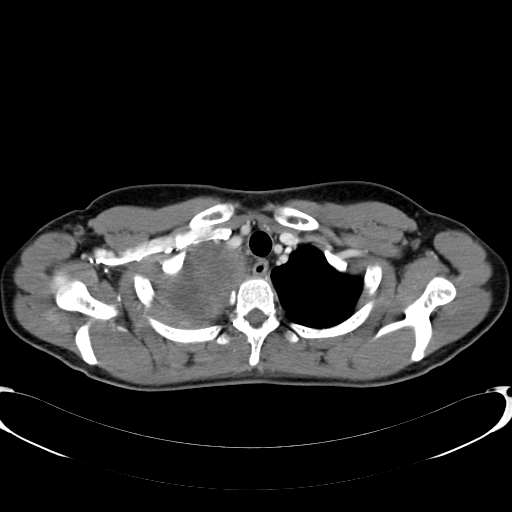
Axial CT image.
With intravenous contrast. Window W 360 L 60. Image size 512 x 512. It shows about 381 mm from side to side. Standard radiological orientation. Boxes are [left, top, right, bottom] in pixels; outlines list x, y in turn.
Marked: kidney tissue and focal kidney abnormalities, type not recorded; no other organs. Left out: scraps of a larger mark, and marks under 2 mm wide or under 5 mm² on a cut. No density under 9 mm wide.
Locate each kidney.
This slice is roughly 23 cm above the level of the kidneys and shows no kidney.
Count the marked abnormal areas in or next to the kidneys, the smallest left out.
None.